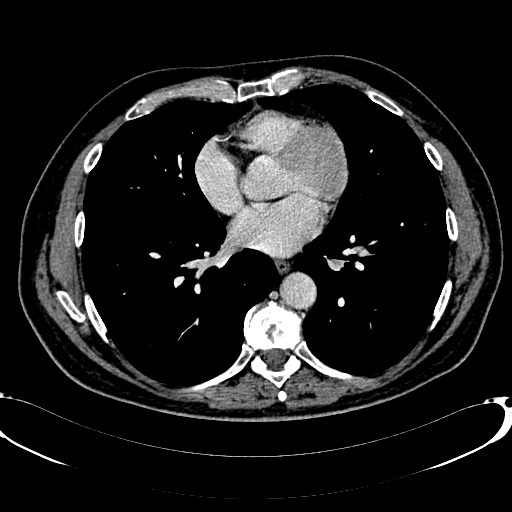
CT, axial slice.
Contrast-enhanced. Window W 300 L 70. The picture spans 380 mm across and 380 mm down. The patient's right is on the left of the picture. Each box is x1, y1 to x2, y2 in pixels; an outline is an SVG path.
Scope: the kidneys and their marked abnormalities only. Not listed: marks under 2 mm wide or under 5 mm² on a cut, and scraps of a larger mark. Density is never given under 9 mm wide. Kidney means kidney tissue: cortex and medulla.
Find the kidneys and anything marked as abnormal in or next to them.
This slice is roughly 8 cm above the level of the kidneys and shows no kidney.